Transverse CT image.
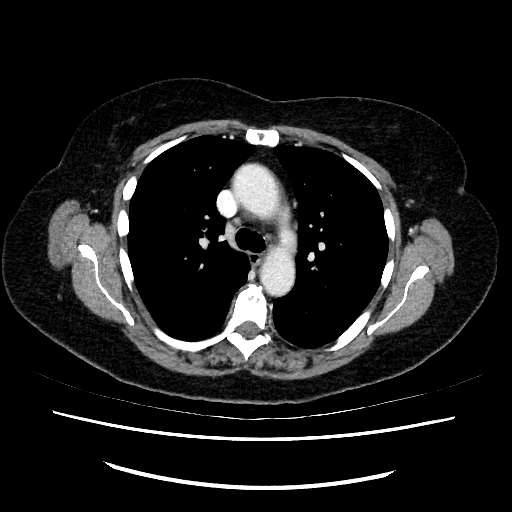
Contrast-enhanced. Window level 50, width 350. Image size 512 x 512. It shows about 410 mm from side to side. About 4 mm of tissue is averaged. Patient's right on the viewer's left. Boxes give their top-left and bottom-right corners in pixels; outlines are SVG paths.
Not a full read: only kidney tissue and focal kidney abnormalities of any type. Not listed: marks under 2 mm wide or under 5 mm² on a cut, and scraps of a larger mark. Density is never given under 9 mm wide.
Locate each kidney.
This slice is about 16 cm above the level of the kidneys and shows no kidney.
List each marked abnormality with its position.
None.